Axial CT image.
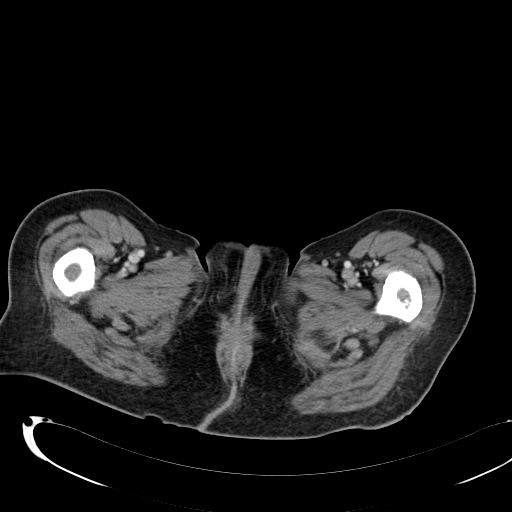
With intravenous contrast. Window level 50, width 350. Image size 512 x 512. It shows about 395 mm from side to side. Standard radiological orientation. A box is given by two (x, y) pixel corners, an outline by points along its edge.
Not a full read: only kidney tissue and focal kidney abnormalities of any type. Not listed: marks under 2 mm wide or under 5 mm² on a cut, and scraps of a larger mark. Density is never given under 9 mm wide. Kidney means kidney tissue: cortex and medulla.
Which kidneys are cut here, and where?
This slice is roughly 20 cm below the level of the kidneys and shows no kidney.
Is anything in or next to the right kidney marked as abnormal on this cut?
No.
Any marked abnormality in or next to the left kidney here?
No.